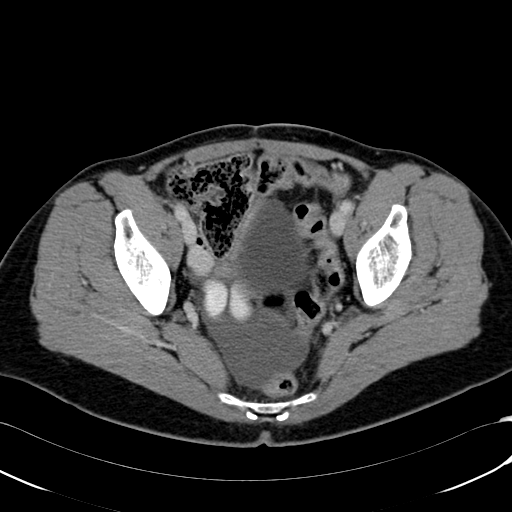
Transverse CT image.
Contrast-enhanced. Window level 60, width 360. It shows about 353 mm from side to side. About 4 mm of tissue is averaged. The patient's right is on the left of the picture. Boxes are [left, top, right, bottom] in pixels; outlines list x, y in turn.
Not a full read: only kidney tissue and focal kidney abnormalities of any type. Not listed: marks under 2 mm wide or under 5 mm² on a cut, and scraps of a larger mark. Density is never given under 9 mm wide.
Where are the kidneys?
This slice is about 13 cm below the level of the kidneys and shows no kidney.
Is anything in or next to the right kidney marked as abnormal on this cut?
No.
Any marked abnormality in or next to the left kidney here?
No.